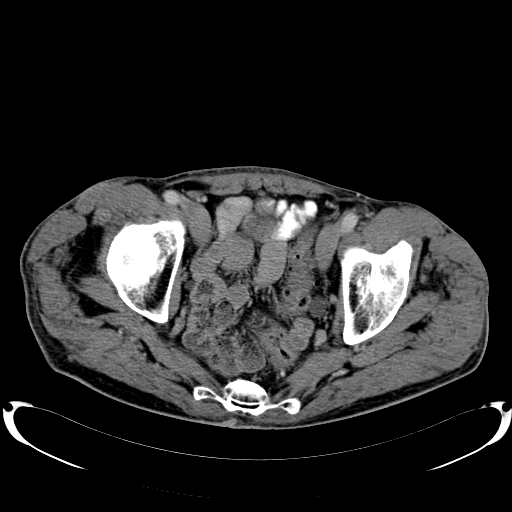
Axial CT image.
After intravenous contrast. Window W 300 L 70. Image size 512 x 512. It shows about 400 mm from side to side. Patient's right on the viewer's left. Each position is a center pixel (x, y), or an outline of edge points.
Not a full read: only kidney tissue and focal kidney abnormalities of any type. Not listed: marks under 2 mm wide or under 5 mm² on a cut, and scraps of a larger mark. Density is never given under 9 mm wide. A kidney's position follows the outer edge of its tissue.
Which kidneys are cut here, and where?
The slice lies below the level of the kidneys, by about 12 cm; no kidney tissue is cut.
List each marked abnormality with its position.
None.